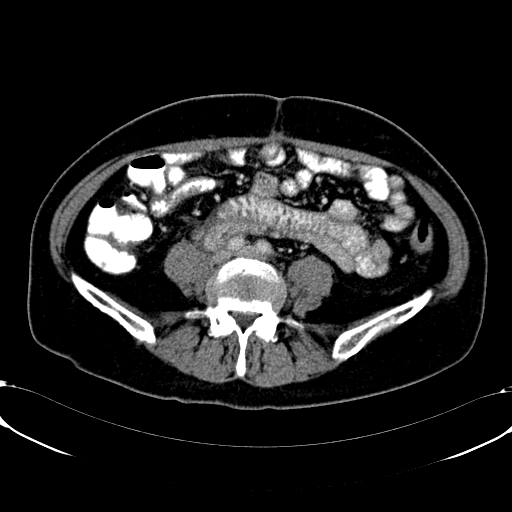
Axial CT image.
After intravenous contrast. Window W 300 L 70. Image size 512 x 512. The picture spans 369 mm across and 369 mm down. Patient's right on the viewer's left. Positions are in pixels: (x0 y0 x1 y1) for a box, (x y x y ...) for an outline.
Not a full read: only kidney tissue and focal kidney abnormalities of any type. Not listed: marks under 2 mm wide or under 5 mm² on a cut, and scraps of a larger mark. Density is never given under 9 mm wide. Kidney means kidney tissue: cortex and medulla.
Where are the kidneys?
The slice lies below the level of the kidneys, by roughly 4 cm; no kidney tissue is cut.
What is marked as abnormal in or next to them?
None.